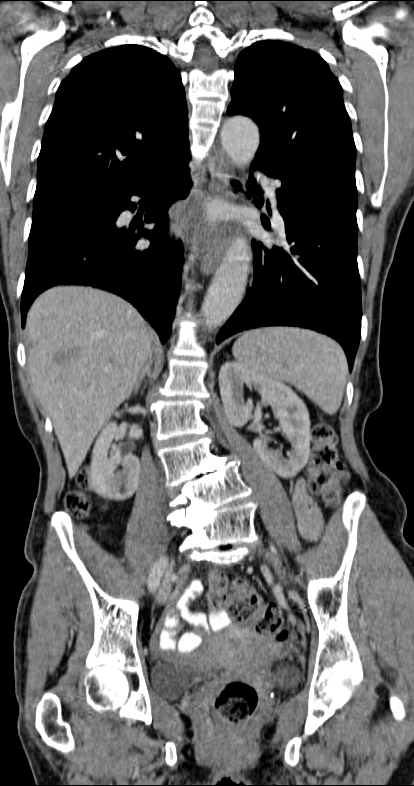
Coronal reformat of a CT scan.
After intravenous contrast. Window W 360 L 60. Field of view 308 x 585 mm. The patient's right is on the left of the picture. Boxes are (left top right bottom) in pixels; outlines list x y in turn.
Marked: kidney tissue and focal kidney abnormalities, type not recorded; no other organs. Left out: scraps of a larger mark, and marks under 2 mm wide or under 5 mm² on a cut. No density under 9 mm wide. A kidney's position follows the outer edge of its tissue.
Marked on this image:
Right kidney tissue: (86 419 142 502). The left renal parenchyma is at (217 359 313 480).
Focal lesion of the right kidney, lower third, 8 x 6 mm, at (118 482 128 495).
No focal abnormality is marked in the left kidney on this image.